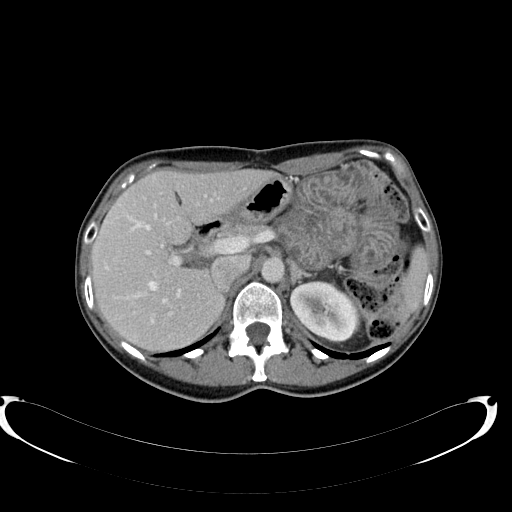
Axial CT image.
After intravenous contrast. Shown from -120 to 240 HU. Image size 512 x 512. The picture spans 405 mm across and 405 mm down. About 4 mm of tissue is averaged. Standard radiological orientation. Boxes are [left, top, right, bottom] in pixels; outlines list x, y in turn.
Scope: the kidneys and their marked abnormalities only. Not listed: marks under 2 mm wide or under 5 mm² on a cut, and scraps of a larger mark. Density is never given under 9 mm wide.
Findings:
No right kidney on this image. The left renal parenchyma is at [289, 281, 359, 343], at the level of its upper pole.